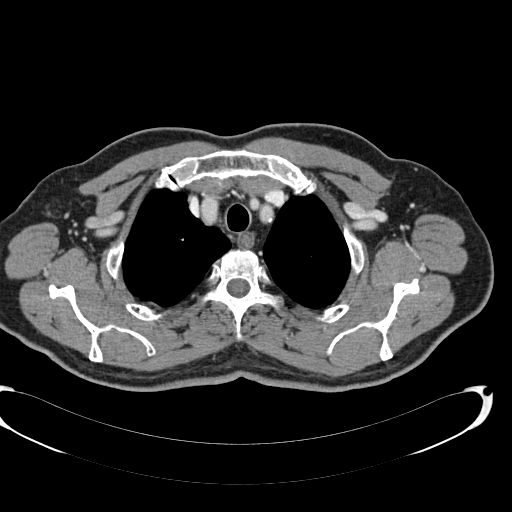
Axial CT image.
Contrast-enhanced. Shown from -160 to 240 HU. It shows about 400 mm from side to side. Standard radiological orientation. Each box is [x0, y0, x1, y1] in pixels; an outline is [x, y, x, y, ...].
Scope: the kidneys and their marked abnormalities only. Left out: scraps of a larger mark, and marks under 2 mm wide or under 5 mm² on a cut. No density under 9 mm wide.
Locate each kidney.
This slice is about 26 cm above the level of the kidney and shows no kidney.
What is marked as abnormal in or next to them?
None.